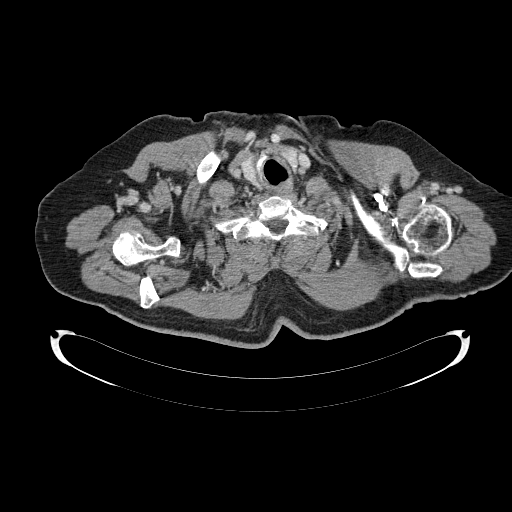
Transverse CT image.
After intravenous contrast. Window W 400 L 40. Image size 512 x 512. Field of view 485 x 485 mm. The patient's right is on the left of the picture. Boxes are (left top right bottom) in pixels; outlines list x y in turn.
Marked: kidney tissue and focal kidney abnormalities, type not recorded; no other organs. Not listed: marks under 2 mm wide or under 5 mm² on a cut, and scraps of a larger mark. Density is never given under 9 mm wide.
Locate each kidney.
This slice is roughly 27 cm above the level of the kidneys and shows no kidney.
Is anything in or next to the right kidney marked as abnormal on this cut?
No.
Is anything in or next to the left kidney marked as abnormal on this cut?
No.